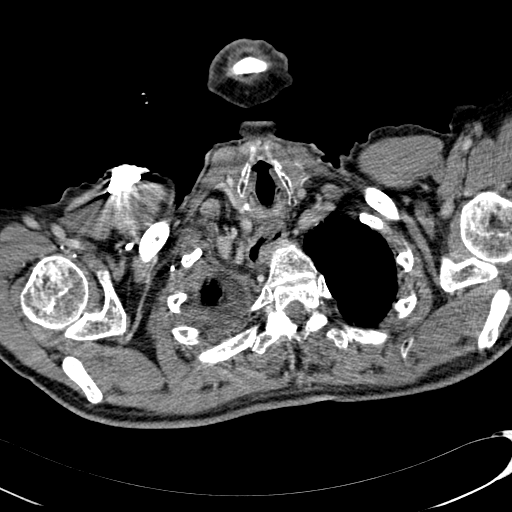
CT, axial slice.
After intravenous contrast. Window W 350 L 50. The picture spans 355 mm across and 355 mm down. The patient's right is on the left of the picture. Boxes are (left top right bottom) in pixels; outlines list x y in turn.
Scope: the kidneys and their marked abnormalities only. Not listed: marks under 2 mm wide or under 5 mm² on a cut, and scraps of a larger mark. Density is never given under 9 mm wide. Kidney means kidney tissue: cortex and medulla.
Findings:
This slice is roughly 24 cm above the level of the kidneys and shows no kidney.